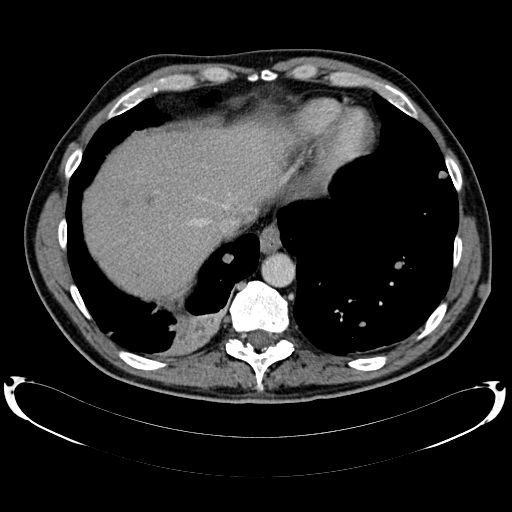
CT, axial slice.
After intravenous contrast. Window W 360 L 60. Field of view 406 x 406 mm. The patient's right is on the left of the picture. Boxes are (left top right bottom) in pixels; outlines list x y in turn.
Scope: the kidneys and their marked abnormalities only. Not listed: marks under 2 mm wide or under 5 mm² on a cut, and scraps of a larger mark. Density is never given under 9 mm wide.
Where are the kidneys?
The slice lies above the level of the kidneys, by roughly 5 cm; no kidney tissue is cut.
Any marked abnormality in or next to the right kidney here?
No.
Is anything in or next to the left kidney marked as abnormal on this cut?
No.